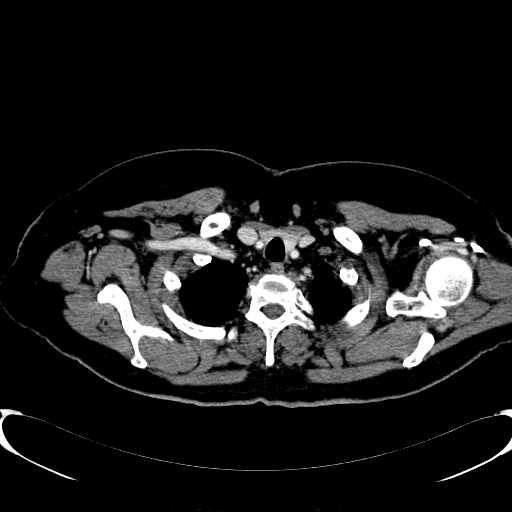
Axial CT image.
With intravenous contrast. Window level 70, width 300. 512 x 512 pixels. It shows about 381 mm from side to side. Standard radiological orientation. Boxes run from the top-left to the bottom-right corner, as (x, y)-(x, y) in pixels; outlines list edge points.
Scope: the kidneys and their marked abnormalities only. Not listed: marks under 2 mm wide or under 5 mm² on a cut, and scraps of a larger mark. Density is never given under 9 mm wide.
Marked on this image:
The slice lies above the level of the kidneys, by about 27 cm; no kidney tissue is cut.